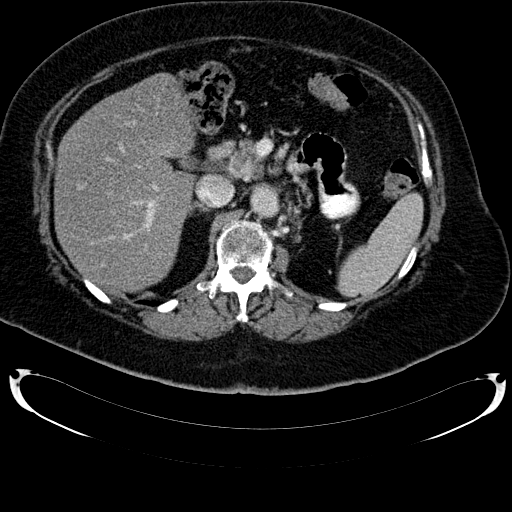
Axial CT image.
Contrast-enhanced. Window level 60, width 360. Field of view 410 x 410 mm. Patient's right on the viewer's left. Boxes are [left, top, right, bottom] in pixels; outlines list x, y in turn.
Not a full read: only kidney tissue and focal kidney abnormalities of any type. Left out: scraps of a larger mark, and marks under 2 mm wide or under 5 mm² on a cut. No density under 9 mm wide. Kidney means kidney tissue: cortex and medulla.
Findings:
No kidney is on this slice, which lies less than 3 cm above the level of the kidney.